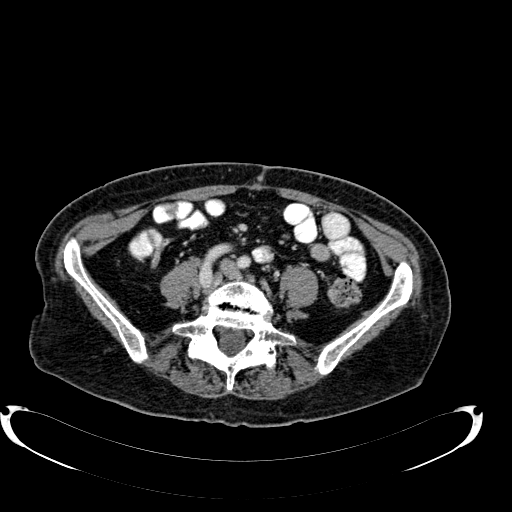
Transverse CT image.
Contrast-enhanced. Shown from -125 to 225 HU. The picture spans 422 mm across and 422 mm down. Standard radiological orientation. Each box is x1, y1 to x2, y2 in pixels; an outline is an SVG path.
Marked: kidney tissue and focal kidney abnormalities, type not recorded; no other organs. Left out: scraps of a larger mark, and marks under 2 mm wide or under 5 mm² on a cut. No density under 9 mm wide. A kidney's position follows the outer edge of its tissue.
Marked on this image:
No kidney is on this slice, which lies roughly 5 cm below the level of the kidneys.